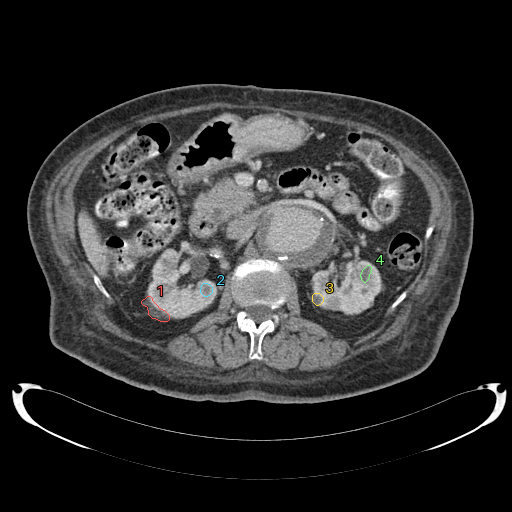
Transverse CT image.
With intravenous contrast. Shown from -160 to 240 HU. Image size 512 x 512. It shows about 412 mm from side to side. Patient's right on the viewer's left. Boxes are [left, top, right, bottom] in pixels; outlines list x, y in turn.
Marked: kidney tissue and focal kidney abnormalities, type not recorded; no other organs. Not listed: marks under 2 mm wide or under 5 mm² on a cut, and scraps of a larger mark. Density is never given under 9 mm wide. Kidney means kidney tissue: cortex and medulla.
Right kidney tissue: outline [167, 249, 174, 249, 173, 251, 178, 256, 177, 268, 179, 276, 176, 283, 177, 286, 185, 288, 193, 287, 205, 280, 213, 282, 217, 286, 218, 290, 214, 300, 200, 313, 179, 318, 170, 317, 159, 310, 149, 298, 149, 286, 152, 279, 153, 269, 155, 267, 157, 260, 163, 253, 167, 251]. The left renal parenchyma is at [310, 259, 384, 316].
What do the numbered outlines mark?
1. 24 x 11 mm focal lesion of the right kidney, posterolateral part, about 0 HU inside, hypodense to the adjacent parenchyma (120 HU).
2. 8 x 8 mm focal lesion of the right kidney, medial part.
3. The left kidney has a focal lesion of 8 x 7 mm, medial part.
4. 12 x 5 mm focal lesion of the left kidney, anterolateral part.
Marked but not outlined on the picture:
Focal lesion of the right kidney, at [161, 257, 168, 264]; under 5 mm on this cut.
The left kidney has a focal lesion of 6 x 4 mm, lateral part, at [360, 287, 369, 294].